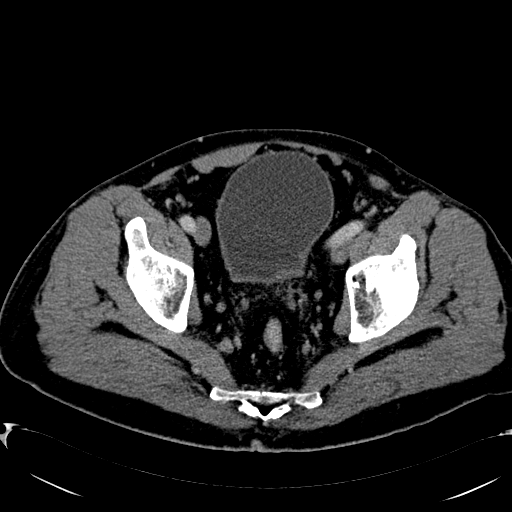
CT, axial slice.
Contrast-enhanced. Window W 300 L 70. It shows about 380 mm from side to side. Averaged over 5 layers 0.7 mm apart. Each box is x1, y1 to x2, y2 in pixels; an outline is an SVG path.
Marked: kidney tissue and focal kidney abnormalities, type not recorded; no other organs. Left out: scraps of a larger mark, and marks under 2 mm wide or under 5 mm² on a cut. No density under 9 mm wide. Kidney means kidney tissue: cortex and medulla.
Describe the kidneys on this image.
The slice lies below the level of the kidney, by roughly 15 cm; no kidney tissue is cut.